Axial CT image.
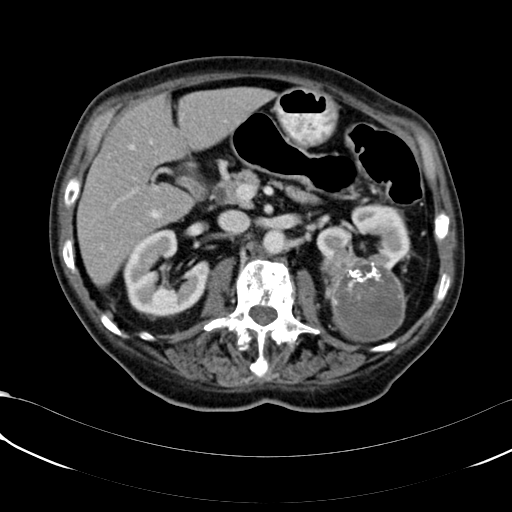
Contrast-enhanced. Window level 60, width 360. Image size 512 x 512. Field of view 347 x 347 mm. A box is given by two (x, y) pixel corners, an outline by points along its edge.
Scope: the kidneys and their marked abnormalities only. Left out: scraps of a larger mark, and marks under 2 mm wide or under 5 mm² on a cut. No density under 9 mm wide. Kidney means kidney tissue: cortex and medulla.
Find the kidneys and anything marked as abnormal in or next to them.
The right renal parenchyma is at (122, 228)-(210, 318), cut through its middle third. Left kidney tissue: outline (367, 206) (384, 207) (395, 211) (404, 225) (405, 232) (407, 232) (409, 235) (409, 251) (408, 249) (405, 255) (393, 267) (391, 272) (382, 265) (377, 263) (364, 262) (354, 264) (342, 264) (330, 259) (324, 259) (318, 248) (317, 239) (321, 232) (332, 227) (340, 227) (340, 229) (343, 229) (347, 233) (349, 237) (348, 246) (353, 253) (357, 255) (353, 256) (355, 257) (370, 257) (371, 257) (368, 255) (373, 254) (380, 245) (378, 239) (376, 236) (378, 236) (363, 235) (359, 233) (355, 228) (355, 223) (353, 220) (353, 214) (357, 209).
Focal abnormality of the left kidney, 68 by 54 mm, outline (325, 259) (331, 259) (343, 264) (353, 264) (363, 262) (378, 263) (383, 265) (392, 272) (399, 279) (399, 281) (402, 282) (402, 290) (406, 304) (406, 314) (400, 326) (388, 336) (374, 342) (360, 342) (346, 338) (336, 324) (334, 317) (334, 310) (332, 307) (333, 303) (331, 298) (331, 279) (323, 270) (322, 265) (322, 262); mean about 55 HU, darker than the nearby kidney tissue (about 90 HU), with spots above 300 HU.
No focal abnormality is marked in the right kidney on this image.